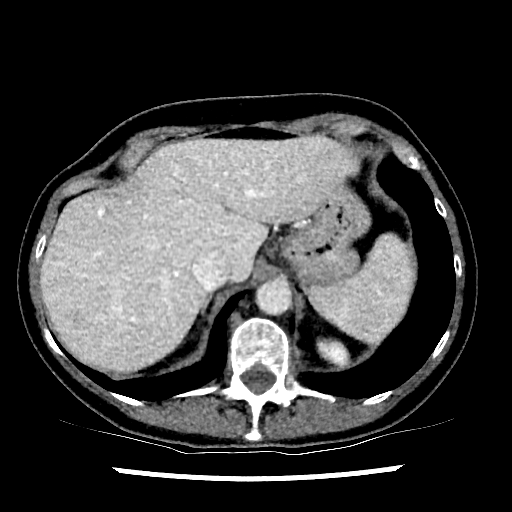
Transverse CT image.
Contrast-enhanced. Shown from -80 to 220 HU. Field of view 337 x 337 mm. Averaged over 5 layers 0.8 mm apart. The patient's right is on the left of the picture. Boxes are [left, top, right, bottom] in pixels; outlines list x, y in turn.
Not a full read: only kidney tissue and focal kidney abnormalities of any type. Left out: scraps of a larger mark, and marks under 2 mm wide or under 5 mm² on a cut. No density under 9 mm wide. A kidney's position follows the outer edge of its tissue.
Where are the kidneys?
No right kidney on this image. Left kidney tissue: outline [321, 340, 330, 340, 331, 342, 342, 343, 345, 346, 345, 348, 348, 351, 349, 354, 348, 363, 346, 365, 337, 365, 336, 363, 328, 362, 326, 359, 324, 359, 319, 354, 318, 349, 318, 343], cut through its upper third.
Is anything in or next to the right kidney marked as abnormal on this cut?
No.
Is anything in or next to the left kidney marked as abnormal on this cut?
No. The left kidney shows no marked abnormality here.